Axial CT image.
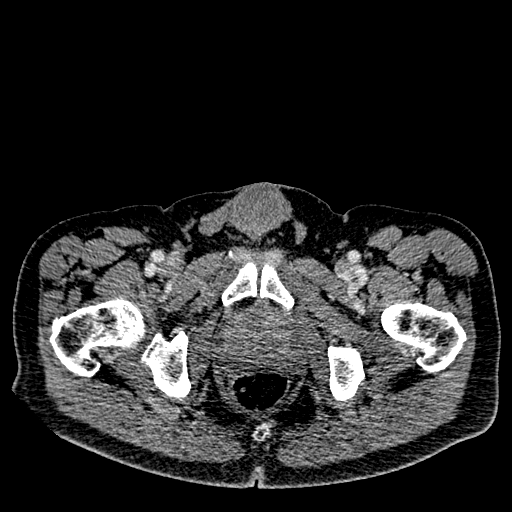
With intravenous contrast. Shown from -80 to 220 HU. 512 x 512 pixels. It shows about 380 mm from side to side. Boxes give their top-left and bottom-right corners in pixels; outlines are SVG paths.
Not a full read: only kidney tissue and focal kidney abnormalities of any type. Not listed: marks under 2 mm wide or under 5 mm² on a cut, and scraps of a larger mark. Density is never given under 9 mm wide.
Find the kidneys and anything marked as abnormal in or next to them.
No kidney is on this slice, which lies about 18 cm below the level of the kidney.